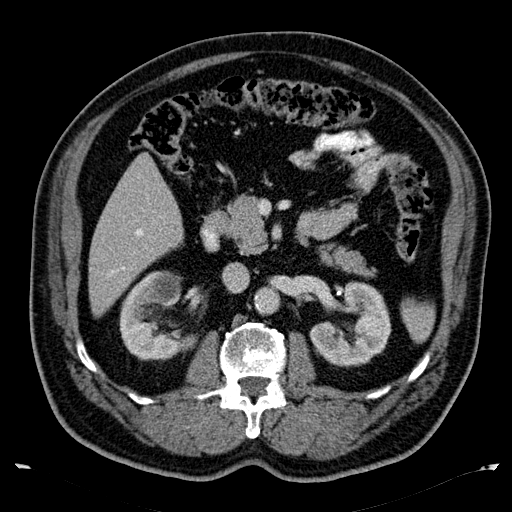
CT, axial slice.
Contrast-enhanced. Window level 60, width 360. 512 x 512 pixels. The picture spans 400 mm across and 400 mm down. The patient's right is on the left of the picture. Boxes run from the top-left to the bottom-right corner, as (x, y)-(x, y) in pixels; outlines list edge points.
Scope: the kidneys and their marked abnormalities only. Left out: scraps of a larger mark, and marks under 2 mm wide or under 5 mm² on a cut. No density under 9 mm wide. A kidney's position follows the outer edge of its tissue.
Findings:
Right kidney tissue: outline (155, 272) (160, 273) (154, 279) (154, 283) (159, 296) (164, 302) (169, 302) (180, 294) (181, 295) (179, 301) (172, 306) (153, 305) (142, 320) (149, 324) (151, 333) (155, 337) (165, 336) (167, 338) (175, 339) (181, 342) (188, 335) (195, 335) (197, 337) (192, 348) (184, 348) (173, 357) (161, 361) (145, 360) (134, 355) (127, 347) (123, 333) (121, 338) (120, 330) (121, 309) (122, 311) (124, 302) (136, 285) (148, 275); the slice crosses its mid portion. Left kidney tissue: outline (353, 282) (371, 285) (381, 294) (385, 305) (387, 306) (390, 319) (390, 327) (392, 328) (392, 332) (390, 333) (387, 346) (385, 347) (384, 351) (379, 355) (373, 357) (366, 364) (343, 366) (333, 364) (332, 362) (326, 360) (323, 356) (321, 356) (317, 352) (314, 344) (312, 343) (310, 333) (311, 329) (315, 325) (321, 323) (330, 323) (334, 326) (336, 335) (337, 331) (343, 338) (347, 340) (350, 344) (352, 344) (356, 341) (356, 339) (360, 336) (360, 335) (357, 332) (357, 321) (362, 314) (362, 309) (362, 308) (360, 311) (348, 311) (346, 301) (344, 300) (344, 288) (348, 283).
The right kidney has a lesion of 24 x 21 mm, anteromedial part, outline (162, 272) (169, 272) (174, 275) (181, 277) (180, 283) (181, 293) (170, 302) (163, 302) (159, 297) (154, 284) (154, 278); about 20 HU inside, lower than the kidney tissue beside it (about 80 HU).